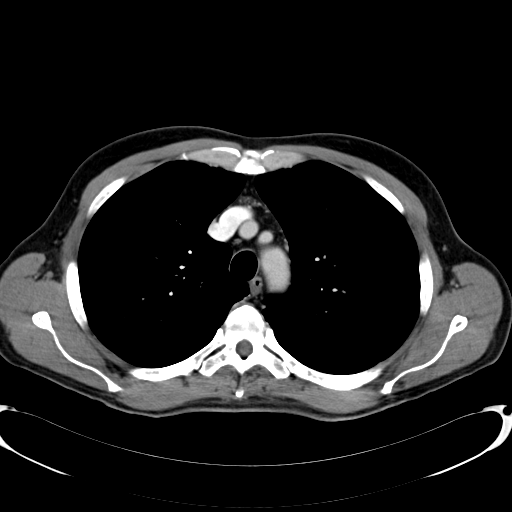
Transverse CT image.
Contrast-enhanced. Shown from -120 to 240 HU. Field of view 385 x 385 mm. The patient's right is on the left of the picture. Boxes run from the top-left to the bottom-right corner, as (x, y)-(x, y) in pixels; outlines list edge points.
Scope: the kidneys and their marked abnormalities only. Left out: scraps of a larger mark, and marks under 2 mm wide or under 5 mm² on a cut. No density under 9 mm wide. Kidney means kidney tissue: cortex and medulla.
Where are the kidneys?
The slice lies above the level of the kidneys, by roughly 23 cm; no kidney tissue is cut.
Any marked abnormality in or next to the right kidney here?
No.
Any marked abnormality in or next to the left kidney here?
No.